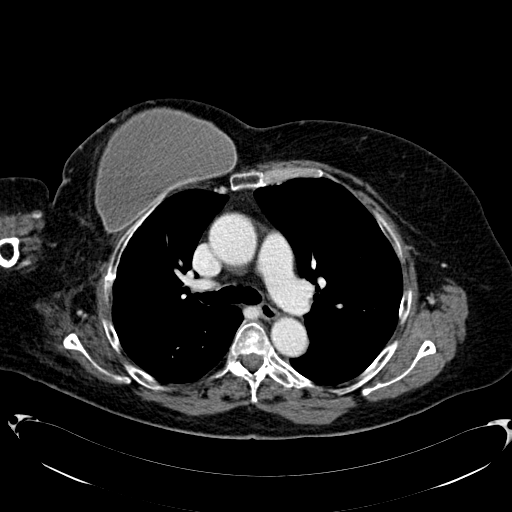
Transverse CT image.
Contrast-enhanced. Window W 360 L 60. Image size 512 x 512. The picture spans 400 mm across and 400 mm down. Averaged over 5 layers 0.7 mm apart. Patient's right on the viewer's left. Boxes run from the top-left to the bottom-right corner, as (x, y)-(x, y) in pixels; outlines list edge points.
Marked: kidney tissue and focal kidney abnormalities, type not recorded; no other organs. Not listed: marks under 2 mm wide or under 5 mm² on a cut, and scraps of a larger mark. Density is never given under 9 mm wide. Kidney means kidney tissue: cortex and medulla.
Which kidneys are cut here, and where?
No kidney is on this slice, which lies about 17 cm above the level of the kidneys.
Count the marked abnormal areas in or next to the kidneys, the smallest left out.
None.